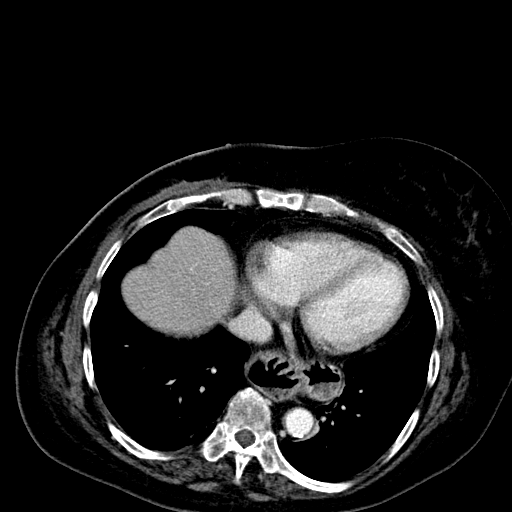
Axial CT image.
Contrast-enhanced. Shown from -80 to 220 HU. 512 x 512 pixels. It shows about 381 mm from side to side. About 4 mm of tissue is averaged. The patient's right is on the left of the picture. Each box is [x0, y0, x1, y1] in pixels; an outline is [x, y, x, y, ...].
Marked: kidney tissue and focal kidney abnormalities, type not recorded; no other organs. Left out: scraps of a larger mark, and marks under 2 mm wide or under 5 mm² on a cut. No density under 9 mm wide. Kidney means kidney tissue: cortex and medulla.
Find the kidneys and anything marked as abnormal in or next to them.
The slice lies above the level of the kidneys, by roughly 6 cm; no kidney tissue is cut.